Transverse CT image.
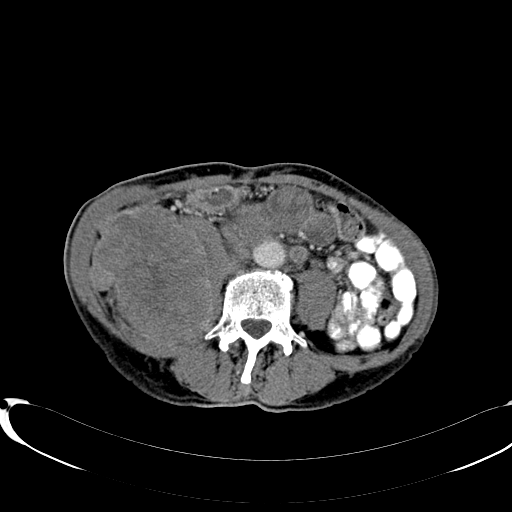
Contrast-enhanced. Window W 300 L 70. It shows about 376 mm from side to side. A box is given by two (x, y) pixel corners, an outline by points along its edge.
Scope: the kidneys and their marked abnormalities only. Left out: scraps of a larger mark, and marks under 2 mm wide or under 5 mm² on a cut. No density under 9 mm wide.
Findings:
This slice is less than 3 cm below the level of the kidneys and shows no kidney.